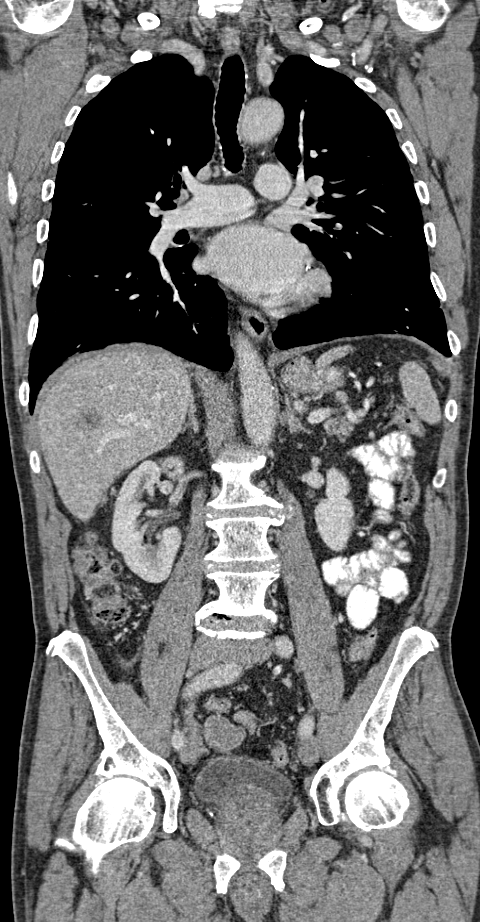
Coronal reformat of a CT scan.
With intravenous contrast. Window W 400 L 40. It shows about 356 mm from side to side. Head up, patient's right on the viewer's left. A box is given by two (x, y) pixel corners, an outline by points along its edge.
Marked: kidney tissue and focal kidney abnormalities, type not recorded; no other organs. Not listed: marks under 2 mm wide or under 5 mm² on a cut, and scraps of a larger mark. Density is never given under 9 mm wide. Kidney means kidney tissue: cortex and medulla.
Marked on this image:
Right kidney tissue: outline (171, 456) (178, 457) (183, 461) (183, 473) (178, 479) (170, 479) (162, 473) (157, 481) (154, 492) (151, 494) (146, 494) (144, 492) (142, 494) (139, 503) (142, 513) (138, 517) (138, 520) (135, 524) (135, 526) (141, 533) (141, 536) (144, 540) (143, 544) (147, 547) (152, 548) (156, 546) (161, 540) (160, 535) (162, 531) (169, 528) (174, 528) (179, 532) (181, 537) (179, 540) (179, 551) (177, 553) (170, 573) (166, 580) (161, 583) (149, 583) (137, 576) (124, 562) (122, 557) (117, 553) (113, 547) (112, 523) (115, 514) (118, 493) (127, 477) (137, 467) (147, 460) (160, 462). Left kidney tissue: outline (330, 470) (338, 470) (345, 477) (346, 484) (348, 486) (347, 499) (352, 504) (353, 511) (355, 513) (355, 521) (348, 533) (349, 538) (346, 541) (343, 550) (340, 552) (335, 551) (331, 546) (322, 540) (315, 522) (315, 513) (318, 503) (326, 500) (329, 497) (327, 495) (326, 487) (327, 476).
No abnormality is recorded in either kidney on this cut.